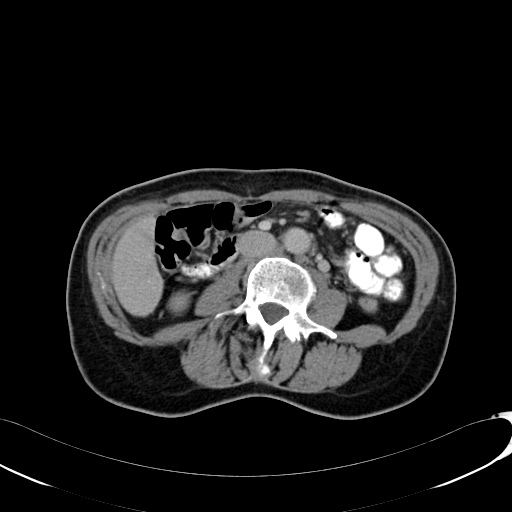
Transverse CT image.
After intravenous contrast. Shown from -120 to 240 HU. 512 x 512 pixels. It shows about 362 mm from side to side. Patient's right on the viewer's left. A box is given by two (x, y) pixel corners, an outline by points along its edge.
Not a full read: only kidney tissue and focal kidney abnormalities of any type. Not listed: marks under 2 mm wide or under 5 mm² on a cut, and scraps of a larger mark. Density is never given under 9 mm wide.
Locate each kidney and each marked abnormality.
Right kidney tissue: outline (178, 291) (187, 291) (188, 293) (190, 293) (191, 301) (190, 306) (188, 307) (187, 310) (184, 313) (174, 314) (170, 310) (168, 304) (170, 303) (171, 297) (175, 293) (177, 293), at the level of its lower pole. The left kidney is not seen on this cut.
No focal abnormality is marked in the right kidney on this image.